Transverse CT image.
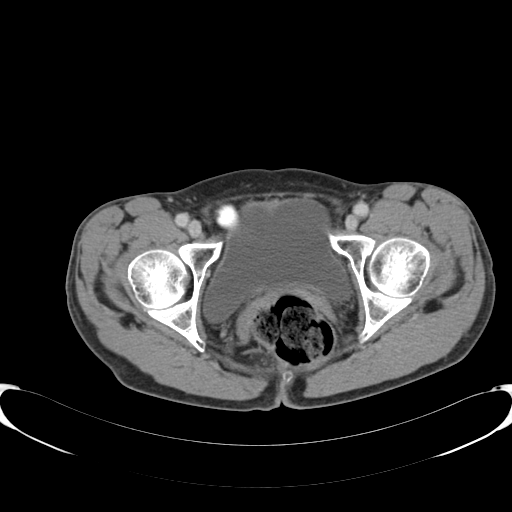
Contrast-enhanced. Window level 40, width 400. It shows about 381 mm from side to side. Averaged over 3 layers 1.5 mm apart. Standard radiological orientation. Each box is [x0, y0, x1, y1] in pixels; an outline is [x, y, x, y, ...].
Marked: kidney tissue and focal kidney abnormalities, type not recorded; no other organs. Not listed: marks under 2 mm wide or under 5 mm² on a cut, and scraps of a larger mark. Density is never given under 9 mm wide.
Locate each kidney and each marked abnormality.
No kidney is on this slice, which lies about 13 cm below the level of the kidneys.